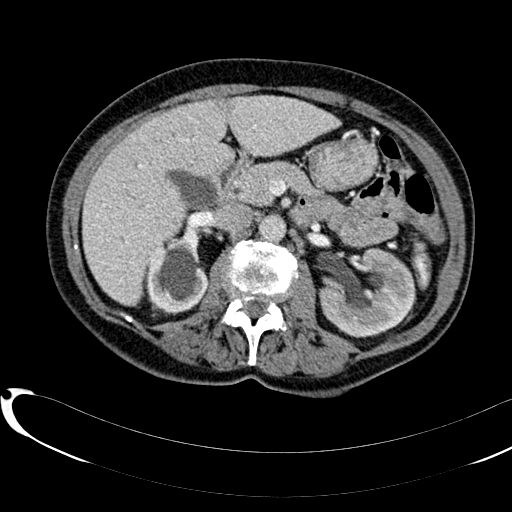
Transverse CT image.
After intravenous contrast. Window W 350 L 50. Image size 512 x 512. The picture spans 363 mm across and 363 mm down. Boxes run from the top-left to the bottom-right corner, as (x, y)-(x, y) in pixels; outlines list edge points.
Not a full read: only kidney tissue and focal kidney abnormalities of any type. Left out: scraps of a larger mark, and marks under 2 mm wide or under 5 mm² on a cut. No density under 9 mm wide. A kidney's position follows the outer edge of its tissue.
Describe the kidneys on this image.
The right renal parenchyma is at (144, 248)-(210, 314). Left kidney (317, 246)-(417, 339), cut through its middle third.
No focal abnormality is marked in either kidney on this image.